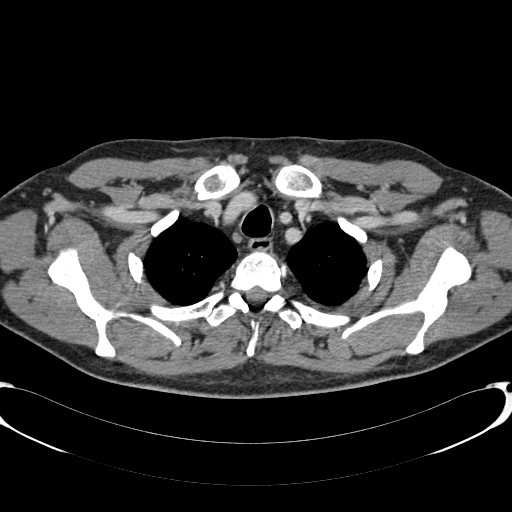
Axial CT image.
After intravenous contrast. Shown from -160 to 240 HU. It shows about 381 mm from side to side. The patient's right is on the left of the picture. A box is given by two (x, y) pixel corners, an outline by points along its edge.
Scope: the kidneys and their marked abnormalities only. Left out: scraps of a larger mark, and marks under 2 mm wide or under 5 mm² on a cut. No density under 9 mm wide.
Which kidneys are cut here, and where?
The slice lies above the level of the kidneys, by roughly 21 cm; no kidney tissue is cut.
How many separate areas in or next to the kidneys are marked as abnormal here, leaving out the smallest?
None.